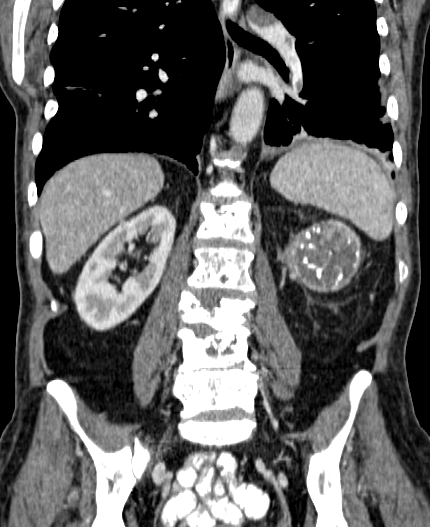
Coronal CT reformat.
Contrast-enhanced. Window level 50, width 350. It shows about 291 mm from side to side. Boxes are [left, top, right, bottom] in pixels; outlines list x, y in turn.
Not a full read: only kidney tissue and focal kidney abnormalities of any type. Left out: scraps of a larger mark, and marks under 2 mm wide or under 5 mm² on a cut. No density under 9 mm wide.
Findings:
The right renal parenchyma is at [71, 204, 178, 332]. No left kidney tissue is outlined on this cut, only the abnormality.
| Finding | Site and notes | Size | Density | Location |
|---|---|---|---|---|
| abnormality, left kidney | - | 57 x 48 mm | attenuation near 65 HU, partly over 300 HU | outline [331, 220, 340, 221, 354, 231, 353, 233, 358, 237, 360, 241, 359, 246, 361, 248, 362, 254, 359, 262, 359, 267, 355, 272, 356, 274, 351, 278, 348, 285, 345, 288, 342, 288, 340, 290, 329, 290, 327, 292, 317, 292, 315, 290, 308, 288, 298, 279, 296, 279, 295, 276, 291, 274, 286, 265, 282, 261, 279, 261, 277, 255, 283, 250, 287, 250, 290, 247, 290, 242, 294, 240, 292, 235, 296, 234, 300, 230, 307, 230, 310, 226, 317, 224, 321, 221] |
The right kidney shows no marked abnormality here.